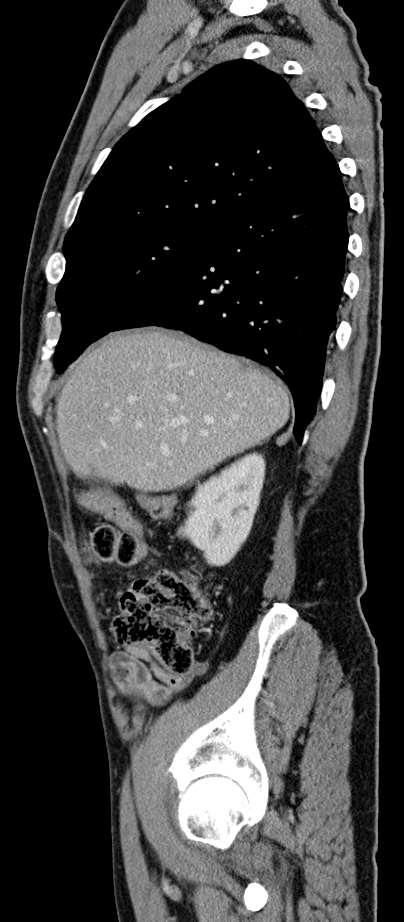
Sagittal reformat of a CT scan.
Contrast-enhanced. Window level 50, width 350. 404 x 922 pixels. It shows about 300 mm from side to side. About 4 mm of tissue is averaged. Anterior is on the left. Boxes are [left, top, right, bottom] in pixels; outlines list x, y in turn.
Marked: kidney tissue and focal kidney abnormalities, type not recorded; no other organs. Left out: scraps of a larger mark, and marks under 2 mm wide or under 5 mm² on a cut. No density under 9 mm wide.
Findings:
Right kidney tissue: outline [247, 453, 258, 453, 265, 465, 265, 478, 263, 480, 263, 485, 260, 492, 260, 501, 257, 513, 245, 541, 231, 561, 225, 564, 209, 564, 205, 562, 200, 549, 192, 542, 190, 538, 179, 531, 183, 524, 189, 519, 189, 515, 195, 509, 191, 504, 191, 499, 196, 491, 212, 476, 234, 466].
[{"finding": "lesion", "kidney": "right", "site": "anterior mid portion", "size": "9 x 7 mm", "location": "[184, 501, 196, 516]"},
{"finding": "lesion", "kidney": "right", "notes": "under 5 mm on this cut", "location": "[243, 505, 249, 511]"}]